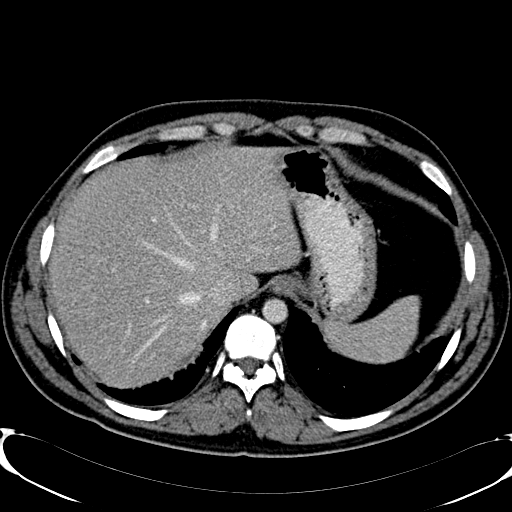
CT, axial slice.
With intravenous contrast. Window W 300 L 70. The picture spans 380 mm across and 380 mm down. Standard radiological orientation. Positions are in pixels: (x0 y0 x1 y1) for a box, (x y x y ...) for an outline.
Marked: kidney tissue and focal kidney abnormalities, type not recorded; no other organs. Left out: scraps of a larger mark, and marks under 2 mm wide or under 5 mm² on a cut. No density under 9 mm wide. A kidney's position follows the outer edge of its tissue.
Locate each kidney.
This slice is about 3 cm above the level of the kidneys and shows no kidney.
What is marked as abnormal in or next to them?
None.